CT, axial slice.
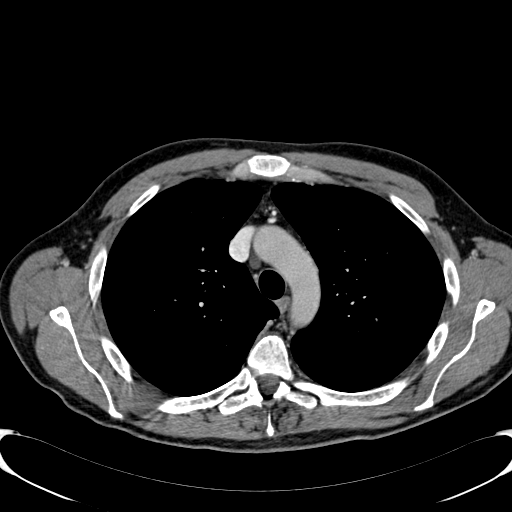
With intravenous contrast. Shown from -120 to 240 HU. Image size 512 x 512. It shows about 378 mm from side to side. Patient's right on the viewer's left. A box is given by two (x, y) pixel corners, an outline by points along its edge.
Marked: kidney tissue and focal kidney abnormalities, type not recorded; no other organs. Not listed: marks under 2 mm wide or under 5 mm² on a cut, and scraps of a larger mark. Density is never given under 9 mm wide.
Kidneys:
The slice lies above the level of the kidney, by roughly 21 cm; no kidney tissue is cut.